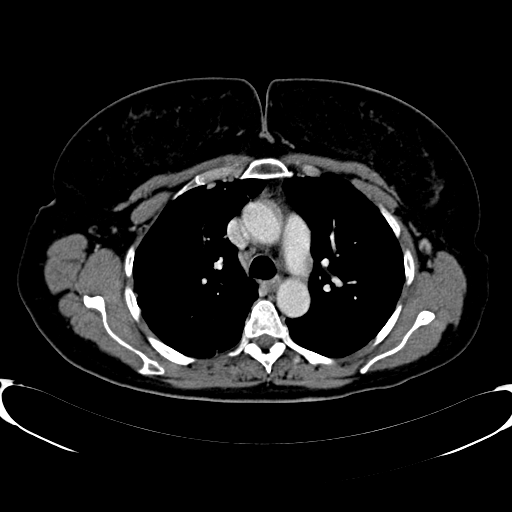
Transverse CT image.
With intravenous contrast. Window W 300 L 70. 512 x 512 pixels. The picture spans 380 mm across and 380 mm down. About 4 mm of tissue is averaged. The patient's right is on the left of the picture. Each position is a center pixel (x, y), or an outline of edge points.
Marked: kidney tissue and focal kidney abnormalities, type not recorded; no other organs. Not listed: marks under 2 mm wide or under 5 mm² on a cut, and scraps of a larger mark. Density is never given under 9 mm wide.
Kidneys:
This slice is about 13 cm above the level of the kidneys and shows no kidney.